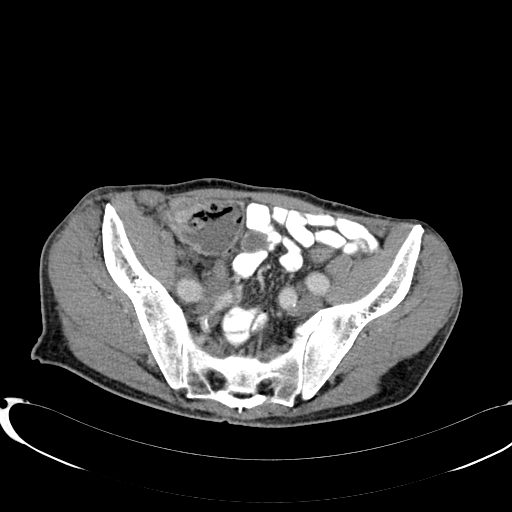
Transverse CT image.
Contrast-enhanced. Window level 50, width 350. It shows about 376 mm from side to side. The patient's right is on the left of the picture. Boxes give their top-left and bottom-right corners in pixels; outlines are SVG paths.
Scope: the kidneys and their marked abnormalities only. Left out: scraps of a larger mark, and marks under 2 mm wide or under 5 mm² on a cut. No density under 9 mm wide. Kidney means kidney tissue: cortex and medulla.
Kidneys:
This slice is about 12 cm below the level of the kidneys and shows no kidney.